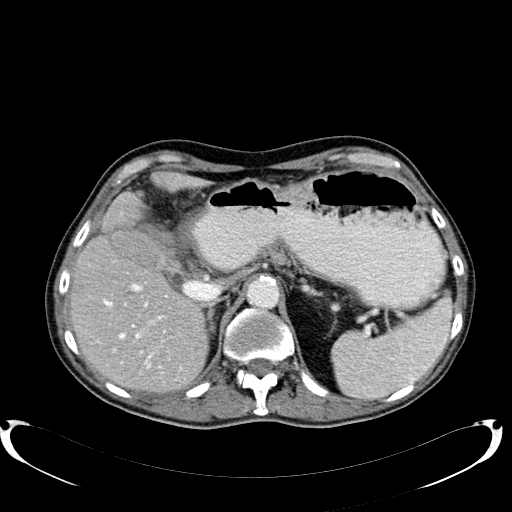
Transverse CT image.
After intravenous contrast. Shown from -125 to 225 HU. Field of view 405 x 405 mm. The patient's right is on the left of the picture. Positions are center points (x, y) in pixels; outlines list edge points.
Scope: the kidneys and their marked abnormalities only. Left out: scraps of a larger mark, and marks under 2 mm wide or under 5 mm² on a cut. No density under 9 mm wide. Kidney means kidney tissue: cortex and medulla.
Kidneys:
No kidney is on this slice, which lies less than 3 cm above the level of the kidney.